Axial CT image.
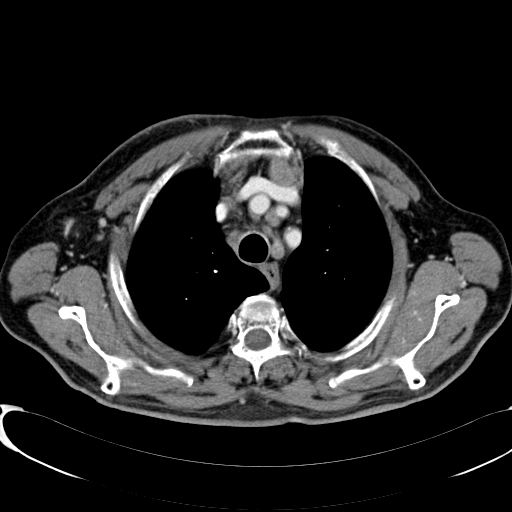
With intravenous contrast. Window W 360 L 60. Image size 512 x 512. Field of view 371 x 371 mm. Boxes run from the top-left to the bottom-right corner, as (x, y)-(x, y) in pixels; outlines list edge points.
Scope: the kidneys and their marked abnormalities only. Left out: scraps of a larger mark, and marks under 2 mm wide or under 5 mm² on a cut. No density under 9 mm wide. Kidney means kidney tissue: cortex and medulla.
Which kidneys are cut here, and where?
The slice lies above the level of the kidneys, by about 20 cm; no kidney tissue is cut.
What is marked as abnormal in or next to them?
None.